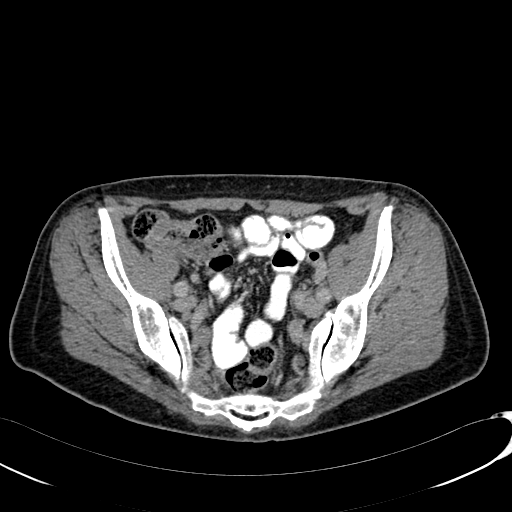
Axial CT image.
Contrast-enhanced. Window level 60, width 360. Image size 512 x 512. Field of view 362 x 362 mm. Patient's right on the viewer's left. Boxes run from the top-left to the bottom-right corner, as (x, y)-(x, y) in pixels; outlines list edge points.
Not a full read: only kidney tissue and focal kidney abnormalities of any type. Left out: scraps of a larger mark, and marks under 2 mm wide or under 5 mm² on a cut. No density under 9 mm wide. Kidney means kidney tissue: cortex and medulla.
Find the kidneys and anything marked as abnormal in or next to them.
No kidney is on this slice, which lies roughly 12 cm below the level of the kidneys.